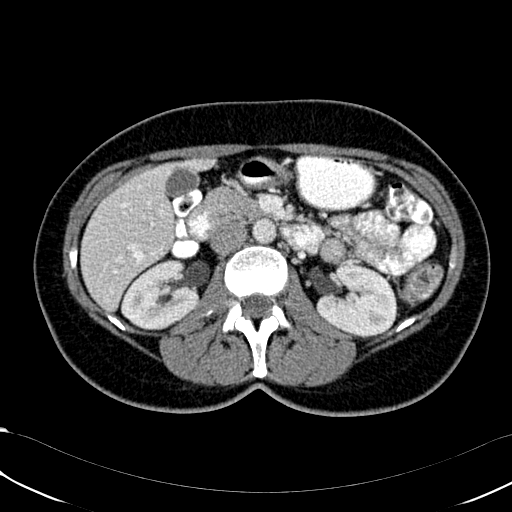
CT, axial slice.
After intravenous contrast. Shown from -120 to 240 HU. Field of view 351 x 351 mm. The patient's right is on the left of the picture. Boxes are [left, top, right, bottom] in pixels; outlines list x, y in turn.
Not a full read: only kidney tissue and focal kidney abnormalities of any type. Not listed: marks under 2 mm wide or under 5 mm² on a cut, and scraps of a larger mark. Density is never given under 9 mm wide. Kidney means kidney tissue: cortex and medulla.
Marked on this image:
Right kidney tissue: [119, 259, 199, 332], at the level of its middle third. The left renal parenchyma is at [316, 263, 399, 339], cut through its middle third.
No focal lesion is recorded in either kidney on this cut.